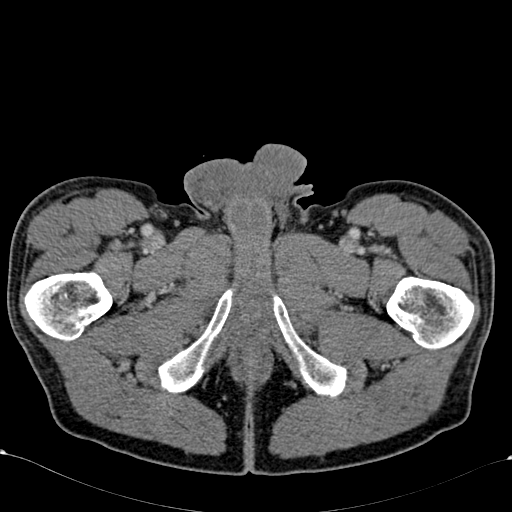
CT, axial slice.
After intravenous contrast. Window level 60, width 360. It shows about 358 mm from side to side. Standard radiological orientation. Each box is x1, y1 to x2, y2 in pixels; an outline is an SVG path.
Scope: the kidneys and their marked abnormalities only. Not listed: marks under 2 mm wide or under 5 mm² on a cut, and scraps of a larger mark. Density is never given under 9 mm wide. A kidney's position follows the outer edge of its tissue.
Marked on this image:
No kidney is on this slice, which lies about 22 cm below the level of the kidney.